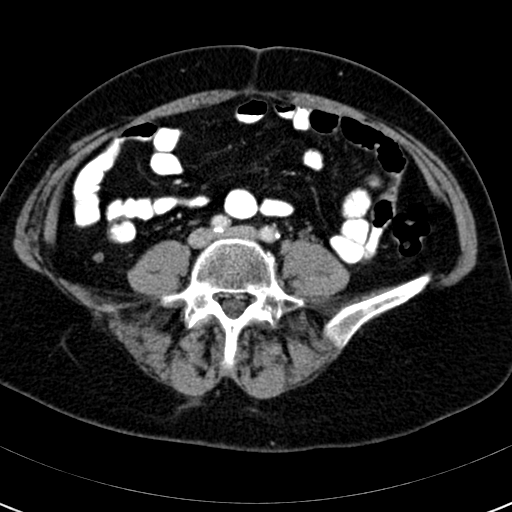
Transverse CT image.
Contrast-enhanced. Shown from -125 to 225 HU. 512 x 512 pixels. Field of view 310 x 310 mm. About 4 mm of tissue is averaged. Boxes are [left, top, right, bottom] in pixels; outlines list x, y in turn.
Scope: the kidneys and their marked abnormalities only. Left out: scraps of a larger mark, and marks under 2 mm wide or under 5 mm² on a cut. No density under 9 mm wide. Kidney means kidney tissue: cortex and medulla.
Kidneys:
This slice is roughly 6 cm below the level of the kidneys and shows no kidney.